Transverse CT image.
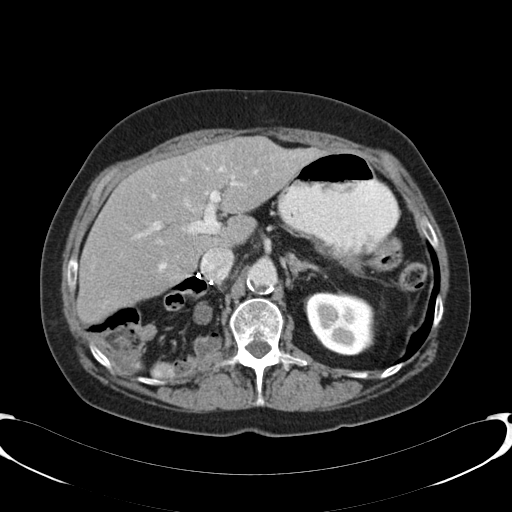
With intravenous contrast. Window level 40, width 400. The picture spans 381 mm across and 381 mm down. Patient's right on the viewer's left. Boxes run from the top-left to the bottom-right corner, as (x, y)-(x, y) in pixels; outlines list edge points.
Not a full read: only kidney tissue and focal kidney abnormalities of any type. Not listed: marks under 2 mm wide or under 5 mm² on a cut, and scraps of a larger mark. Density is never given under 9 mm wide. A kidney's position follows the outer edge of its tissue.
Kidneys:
No right kidney on this image. Left kidney tissue: (305, 291)-(374, 357), at the level of its upper pole.
The left kidney shows no marked focal abnormality here.